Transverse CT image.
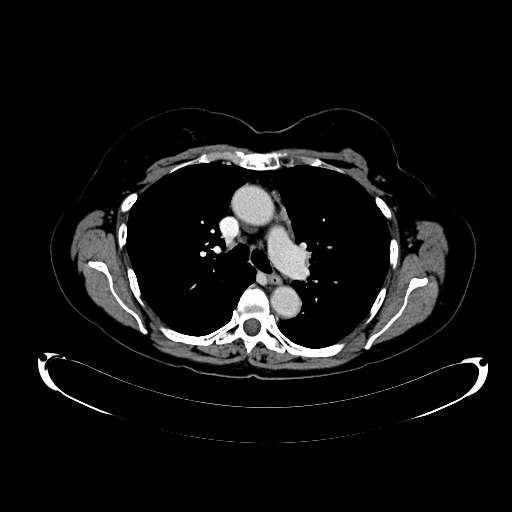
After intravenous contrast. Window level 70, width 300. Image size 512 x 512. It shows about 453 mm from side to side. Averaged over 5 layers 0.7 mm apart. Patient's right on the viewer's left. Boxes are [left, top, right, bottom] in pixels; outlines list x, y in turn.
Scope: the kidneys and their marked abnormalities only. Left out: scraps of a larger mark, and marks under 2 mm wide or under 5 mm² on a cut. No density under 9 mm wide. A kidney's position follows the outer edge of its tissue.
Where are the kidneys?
No kidney is on this slice, which lies roughly 18 cm above the level of the kidneys.
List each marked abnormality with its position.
None.